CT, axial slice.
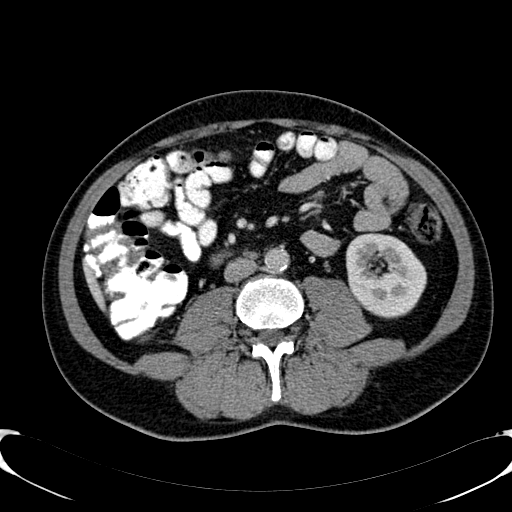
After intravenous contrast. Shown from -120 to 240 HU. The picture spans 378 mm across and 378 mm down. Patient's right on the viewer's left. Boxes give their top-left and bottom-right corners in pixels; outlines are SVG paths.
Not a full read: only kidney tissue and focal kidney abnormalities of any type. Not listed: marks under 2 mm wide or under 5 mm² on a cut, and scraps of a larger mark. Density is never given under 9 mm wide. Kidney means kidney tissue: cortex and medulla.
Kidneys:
The right kidney is absent. Left kidney tissue: outline M364 234L389 235L391 237L397 238L398 240L404 242L406 246L424 265L425 273L427 274V283L425 284L423 294L420 296L419 301L408 313L402 314L401 316L397 317L378 316L377 314L367 310L352 293L348 282L347 251L349 244L356 237Z, cut through its lower third.
| Finding | Site and notes | Size | Density | Location |
|---|---|---|---|---|
| lesion, left kidney | seen only at its margin on this cut | - | - | x1=370 y1=251 x2=379 y2=262 |